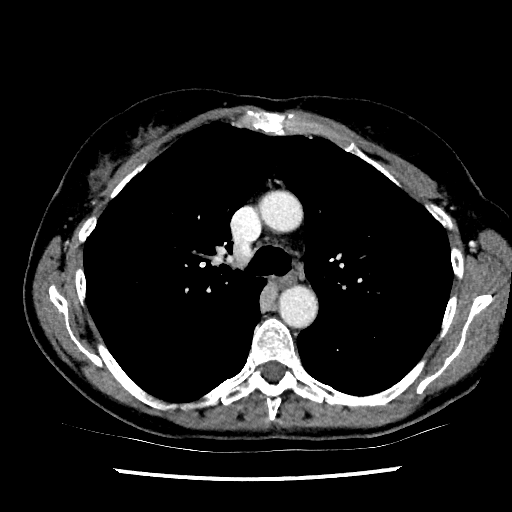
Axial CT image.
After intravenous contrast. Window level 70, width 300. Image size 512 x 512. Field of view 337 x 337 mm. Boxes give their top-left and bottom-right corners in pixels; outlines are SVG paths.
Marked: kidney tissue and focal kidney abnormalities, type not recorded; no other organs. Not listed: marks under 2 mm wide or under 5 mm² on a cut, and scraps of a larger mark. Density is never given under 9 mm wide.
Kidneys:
No kidney is on this slice, which lies roughly 18 cm above the level of the kidneys.